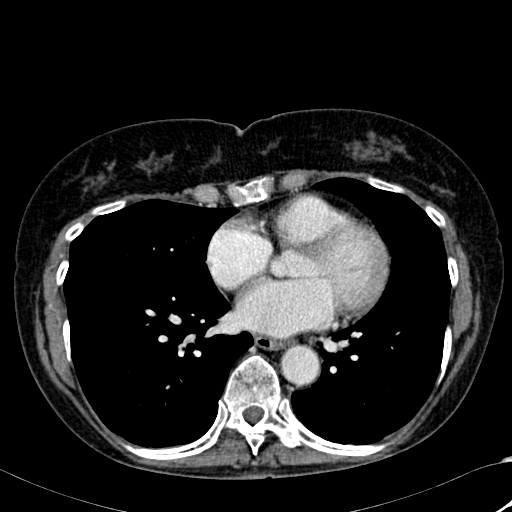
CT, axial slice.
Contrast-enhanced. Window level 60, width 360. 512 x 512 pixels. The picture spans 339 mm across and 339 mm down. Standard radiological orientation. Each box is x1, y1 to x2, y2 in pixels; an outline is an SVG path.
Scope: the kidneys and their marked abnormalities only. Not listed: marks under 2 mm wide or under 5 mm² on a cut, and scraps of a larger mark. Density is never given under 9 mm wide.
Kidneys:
This slice is about 9 cm above the level of the kidney and shows no kidney.